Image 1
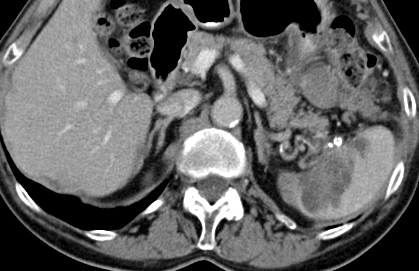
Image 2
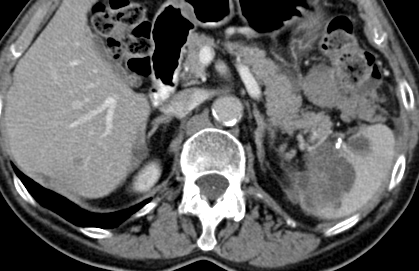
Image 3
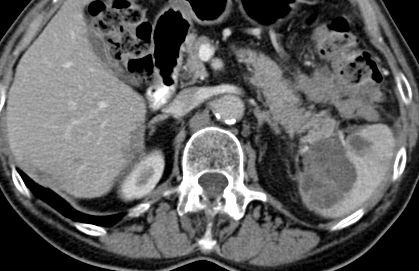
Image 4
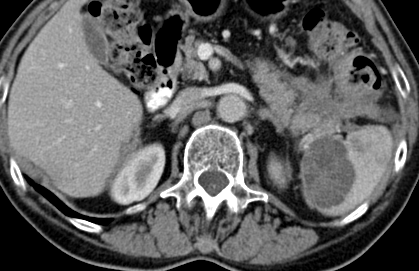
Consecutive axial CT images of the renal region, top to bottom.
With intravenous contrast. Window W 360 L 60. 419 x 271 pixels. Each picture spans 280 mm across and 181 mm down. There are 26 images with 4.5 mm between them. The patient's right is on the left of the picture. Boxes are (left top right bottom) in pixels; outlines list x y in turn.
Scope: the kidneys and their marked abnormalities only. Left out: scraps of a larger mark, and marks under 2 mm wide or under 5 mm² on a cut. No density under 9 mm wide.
The right kidney comes into view on image 2. Left kidney: first seen on image 4. On image 4, right kidney (109 142 167 206) and left kidney (267 158 289 185). No lesion is marked on images 1 to 4.
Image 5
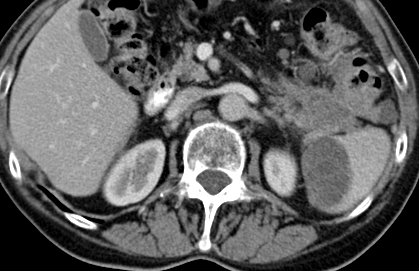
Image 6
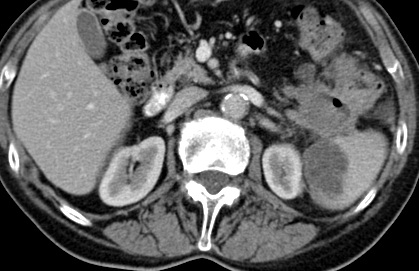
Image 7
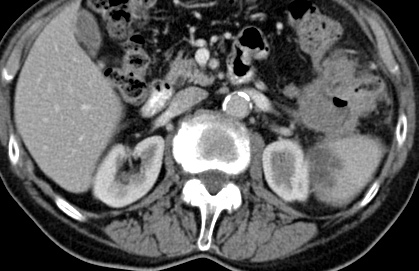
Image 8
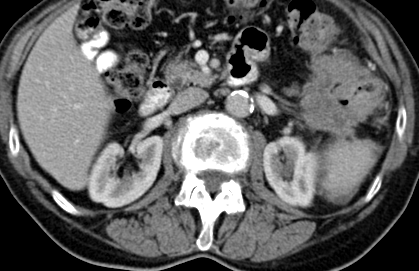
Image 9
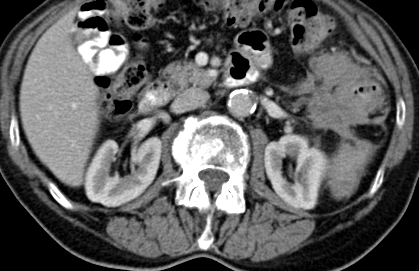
Image 7: right kidney (93 135 167 210) and left kidney (260 139 310 203). Right renal lesion, seen on image 9, (134 179 141 185); under 5 mm on this cut.
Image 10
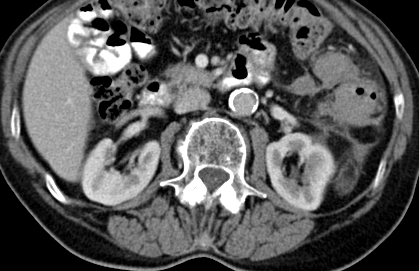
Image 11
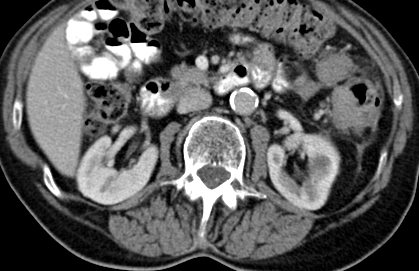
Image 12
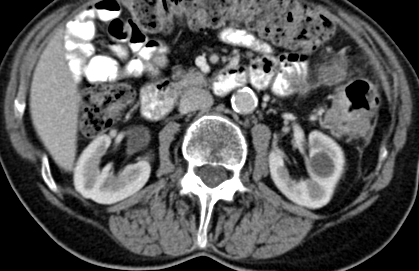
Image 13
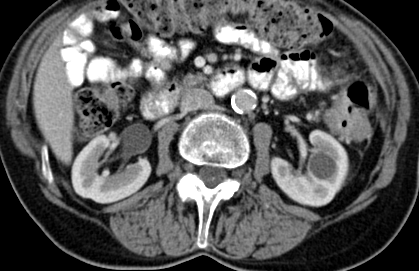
Image 12: right kidney (72 132 152 206) and left kidney (268 129 347 211). A lesion on the left continues beyond image 13.
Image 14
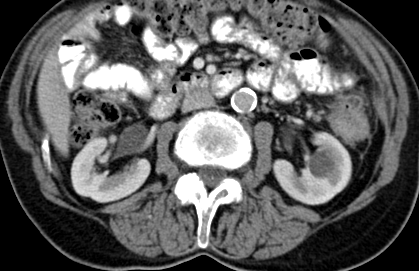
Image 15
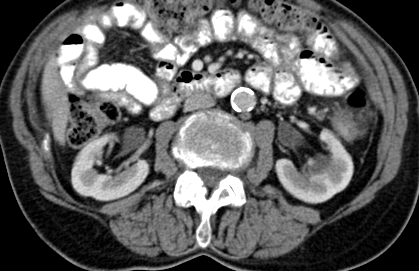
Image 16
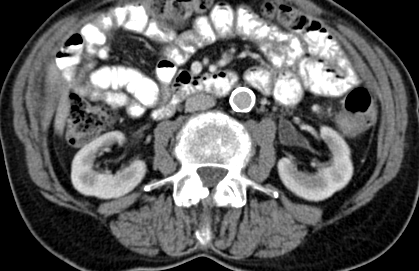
Image 14: right kidney (69 135 152 205) and left kidney outline (316 132 328 132 329 134 336 137 342 143 342 145 348 150 349 157 351 158 352 173 348 185 342 191 338 192 330 201 319 205 310 205 295 200 283 191 282 187 279 185 276 177 274 176 273 165 276 159 285 159 294 167 294 169 299 174 300 174 301 171 309 166 313 174 320 177 325 175 331 167 331 160 329 156 325 153 316 153 318 147 313 141 313 137 315 136). 19 x 17 mm lesion of the left kidney, interpolar region, on images 11 to 15, widest on image 13 at (308 152 337 180); attenuation near 20 HU, near water density, hypodense to the adjacent parenchyma (125 HU).
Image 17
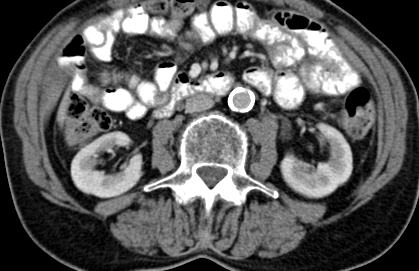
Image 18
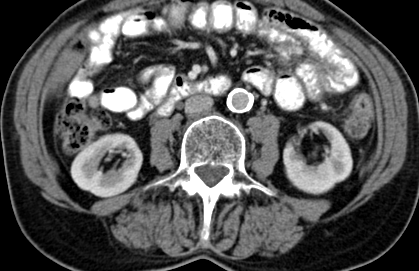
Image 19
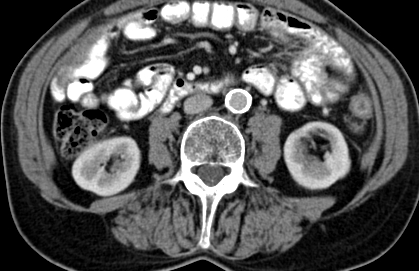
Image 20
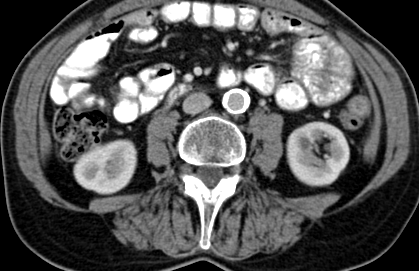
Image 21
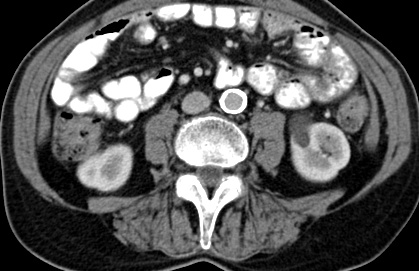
On image 17, right kidney (68 130 144 199) and left kidney (278 121 355 199). A lesion on the left continues beyond image 21.
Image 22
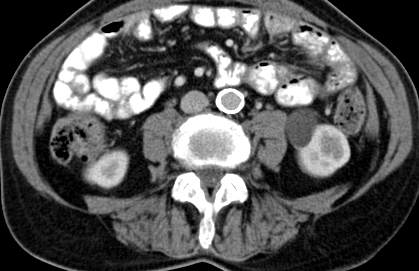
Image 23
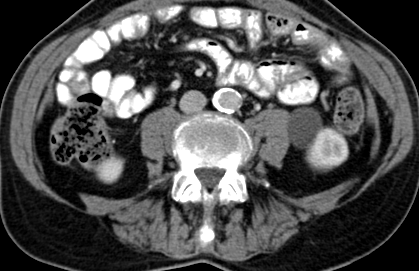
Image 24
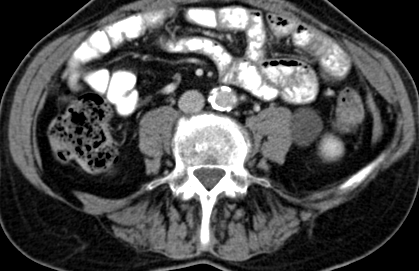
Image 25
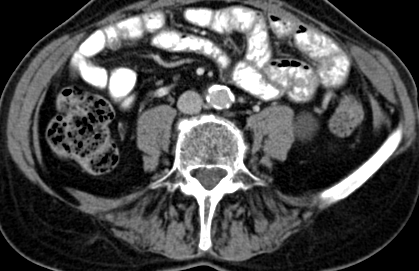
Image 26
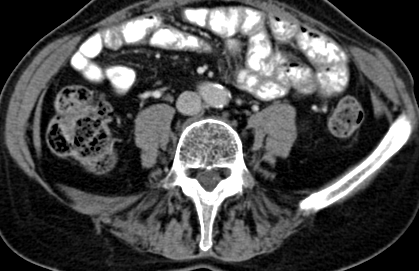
On image 22, right kidney (84 147 131 190) and left kidney outline (318 121 325 125 330 125 341 130 345 135 348 144 350 145 350 158 347 163 329 176 315 176 308 173 300 163 299 154 295 149 302 148 309 142 312 137 312 133 318 124). 29 x 24 mm lesion of the left kidney, anteromedial lower pole, on images 20 to 25, widest on image 23 at (285 106 324 151); attenuation near 5 HU, close to water in density. The right kidney ends on image 23. Left kidney: last seen on image 24.
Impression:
Right kidney: about 10.5 cm long, about 110 mL of kidney tissue, one marked lesion.
The left kidney measures about 10.5 cm from pole to pole (tissue volume about 100 mL), with two marked lesions.